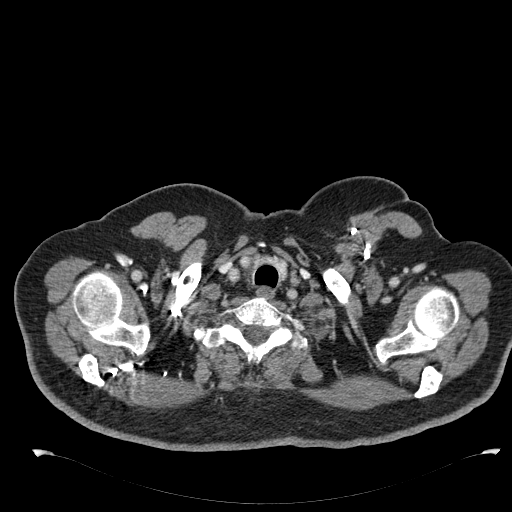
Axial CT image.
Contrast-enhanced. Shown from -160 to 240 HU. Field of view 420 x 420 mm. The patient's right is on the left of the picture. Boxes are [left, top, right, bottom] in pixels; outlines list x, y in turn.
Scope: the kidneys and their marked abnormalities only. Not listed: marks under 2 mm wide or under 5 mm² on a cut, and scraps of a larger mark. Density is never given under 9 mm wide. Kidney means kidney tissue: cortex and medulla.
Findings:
No kidney is on this slice, which lies roughly 27 cm above the level of the kidneys.